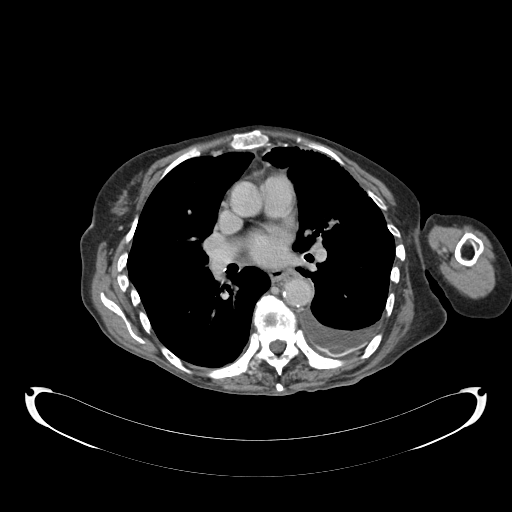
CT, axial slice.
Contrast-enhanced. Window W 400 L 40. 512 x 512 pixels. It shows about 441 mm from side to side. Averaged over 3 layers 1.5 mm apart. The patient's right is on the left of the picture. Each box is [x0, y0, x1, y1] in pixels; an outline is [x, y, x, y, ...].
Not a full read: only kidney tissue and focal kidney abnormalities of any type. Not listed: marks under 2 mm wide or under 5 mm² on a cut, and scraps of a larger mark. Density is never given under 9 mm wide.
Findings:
No kidney is on this slice, which lies roughly 11 cm above the level of the kidneys.